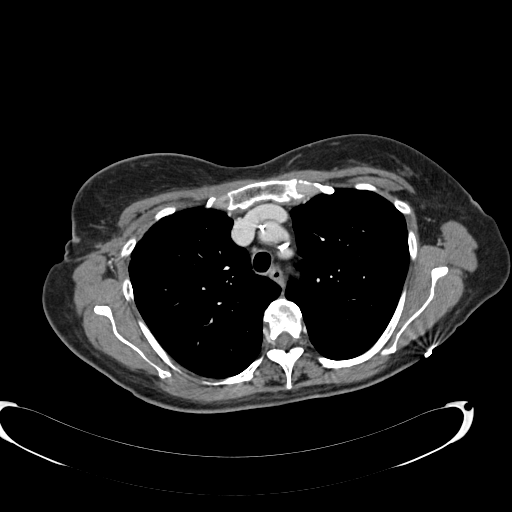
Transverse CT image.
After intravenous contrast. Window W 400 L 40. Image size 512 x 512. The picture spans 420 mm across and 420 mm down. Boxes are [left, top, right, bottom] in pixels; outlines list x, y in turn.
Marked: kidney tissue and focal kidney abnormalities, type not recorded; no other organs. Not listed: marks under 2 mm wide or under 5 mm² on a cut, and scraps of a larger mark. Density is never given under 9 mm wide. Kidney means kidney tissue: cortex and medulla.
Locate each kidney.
The slice lies above the level of the kidneys, by about 19 cm; no kidney tissue is cut.
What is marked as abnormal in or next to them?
None.